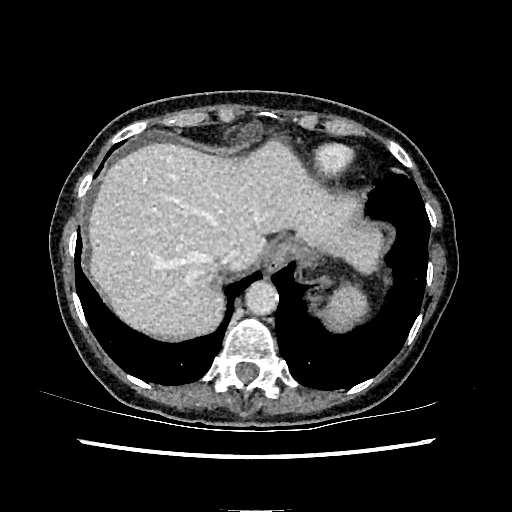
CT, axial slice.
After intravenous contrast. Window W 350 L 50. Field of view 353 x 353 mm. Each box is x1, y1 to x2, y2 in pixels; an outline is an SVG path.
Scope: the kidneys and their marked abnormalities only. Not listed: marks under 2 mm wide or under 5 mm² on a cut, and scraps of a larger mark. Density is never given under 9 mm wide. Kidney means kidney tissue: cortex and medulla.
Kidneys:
This slice is roughly 3 cm above the level of the kidneys and shows no kidney.